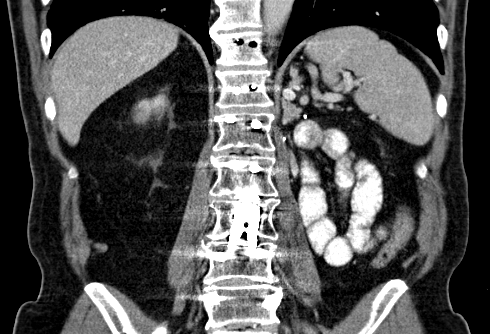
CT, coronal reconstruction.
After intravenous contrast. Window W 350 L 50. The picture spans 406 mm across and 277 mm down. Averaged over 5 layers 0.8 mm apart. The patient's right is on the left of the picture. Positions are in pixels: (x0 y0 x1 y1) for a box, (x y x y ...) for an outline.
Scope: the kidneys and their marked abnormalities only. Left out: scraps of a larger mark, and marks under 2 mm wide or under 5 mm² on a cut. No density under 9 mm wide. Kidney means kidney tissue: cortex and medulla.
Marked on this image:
Right kidney tissue: outline (158 97 166 98 166 104 162 109 159 109 155 114 149 117 145 117 142 114 135 111 136 108 144 103 148 99 154 99). The left kidney is not seen on this cut.
No focal abnormality is marked in the right kidney on this image.